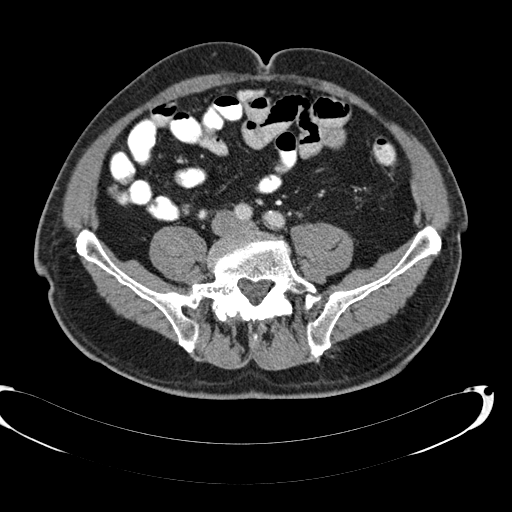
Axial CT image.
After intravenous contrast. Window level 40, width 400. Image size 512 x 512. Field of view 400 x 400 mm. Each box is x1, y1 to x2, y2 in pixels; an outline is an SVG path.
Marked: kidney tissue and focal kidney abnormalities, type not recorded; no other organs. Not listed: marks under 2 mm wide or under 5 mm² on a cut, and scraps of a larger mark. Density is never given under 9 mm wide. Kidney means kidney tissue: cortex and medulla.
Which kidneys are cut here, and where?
No kidney is on this slice, which lies roughly 5 cm below the level of the kidney.
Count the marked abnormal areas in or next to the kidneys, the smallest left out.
None.